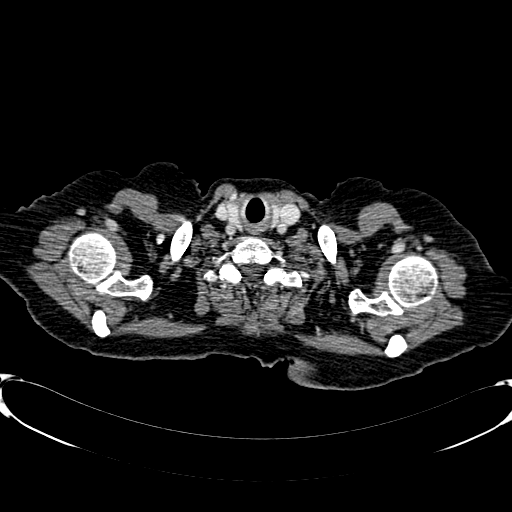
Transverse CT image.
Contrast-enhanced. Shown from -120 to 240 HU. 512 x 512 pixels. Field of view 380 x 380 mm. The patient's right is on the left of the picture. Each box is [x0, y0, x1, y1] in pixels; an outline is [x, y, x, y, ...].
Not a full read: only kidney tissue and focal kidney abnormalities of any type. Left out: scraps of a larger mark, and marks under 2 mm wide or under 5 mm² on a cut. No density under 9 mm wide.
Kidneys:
No kidney is on this slice, which lies roughly 30 cm above the level of the kidney.